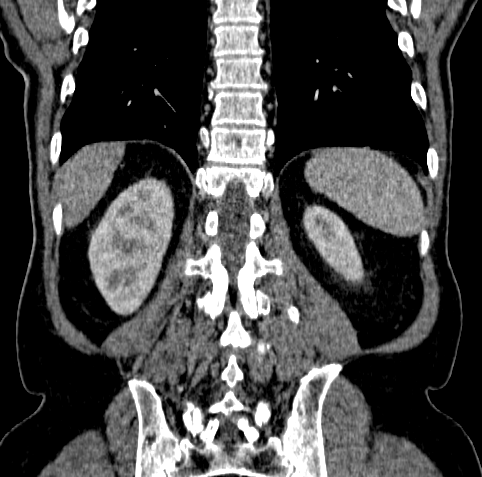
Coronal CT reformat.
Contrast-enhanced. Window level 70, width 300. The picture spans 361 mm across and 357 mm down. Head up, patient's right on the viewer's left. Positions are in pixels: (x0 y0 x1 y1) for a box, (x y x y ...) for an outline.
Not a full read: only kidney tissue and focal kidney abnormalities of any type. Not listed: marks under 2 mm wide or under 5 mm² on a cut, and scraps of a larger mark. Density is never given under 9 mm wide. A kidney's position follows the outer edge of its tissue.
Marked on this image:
Right kidney tissue: outline (142 178 154 178 164 183 172 195 174 203 174 220 169 236 167 251 163 256 164 261 150 293 136 311 129 315 120 315 113 311 106 303 101 292 97 287 90 265 89 245 91 242 91 238 94 235 96 229 99 226 110 205 122 191). Left kidney tissue: outline (310 205 315 205 318 207 326 207 328 210 332 211 334 214 344 221 348 229 348 232 354 241 360 258 363 261 363 272 357 279 350 279 342 273 340 273 320 253 318 248 308 236 304 225 304 213 307 207).
No focal abnormality is marked in either kidney on this image.